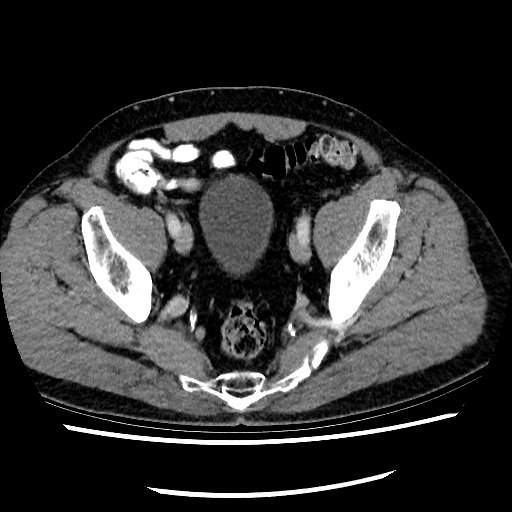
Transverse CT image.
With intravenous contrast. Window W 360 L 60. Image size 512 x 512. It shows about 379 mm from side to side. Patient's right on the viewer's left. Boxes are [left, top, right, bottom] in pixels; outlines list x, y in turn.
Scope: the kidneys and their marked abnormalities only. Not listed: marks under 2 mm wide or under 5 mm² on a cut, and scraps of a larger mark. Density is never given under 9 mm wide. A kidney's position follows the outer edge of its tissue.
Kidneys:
The slice lies below the level of the kidneys, by roughly 14 cm; no kidney tissue is cut.